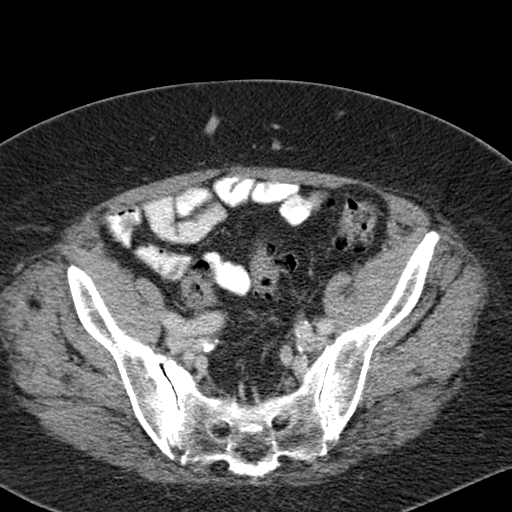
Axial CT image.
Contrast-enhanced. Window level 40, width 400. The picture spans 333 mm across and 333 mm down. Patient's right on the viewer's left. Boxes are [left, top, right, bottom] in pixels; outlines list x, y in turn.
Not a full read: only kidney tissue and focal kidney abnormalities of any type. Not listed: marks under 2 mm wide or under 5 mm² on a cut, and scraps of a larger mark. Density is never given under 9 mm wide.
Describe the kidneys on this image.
This slice is about 9 cm below the level of the kidneys and shows no kidney.